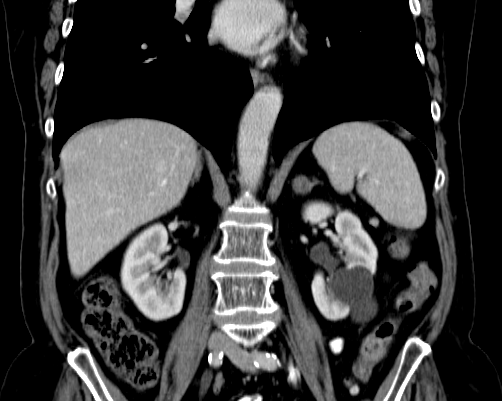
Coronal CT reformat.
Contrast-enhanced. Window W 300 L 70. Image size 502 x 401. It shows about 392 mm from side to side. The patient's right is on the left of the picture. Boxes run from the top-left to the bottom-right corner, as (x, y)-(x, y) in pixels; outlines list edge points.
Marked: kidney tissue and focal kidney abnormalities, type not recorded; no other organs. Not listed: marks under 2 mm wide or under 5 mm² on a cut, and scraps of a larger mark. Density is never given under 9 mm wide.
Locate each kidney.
Right kidney tissue: outline (154, 224) (162, 224) (166, 228) (167, 247) (160, 255) (158, 258) (160, 259) (160, 263) (155, 265) (154, 272) (157, 277) (163, 283) (164, 283) (171, 277) (176, 269) (182, 268) (186, 279) (183, 305) (180, 312) (174, 317) (162, 321) (150, 320) (140, 311) (133, 300) (125, 291) (121, 278) (124, 258) (129, 245) (141, 232). Left kidney tissue: in three parts, outline (311, 203) (325, 203) (327, 205) (330, 205) (332, 208) (331, 216) (323, 222) (313, 225) (309, 223) (304, 219) (303, 213) (306, 206), outline (316, 274) (321, 274) (324, 278) (330, 281) (329, 283) (331, 284) (330, 290) (340, 301) (349, 307) (349, 313) (343, 319) (338, 321) (326, 319) (323, 317) (320, 312) (312, 294) (312, 281) and outline (340, 211) (349, 211) (356, 215) (361, 221) (363, 228) (371, 237) (375, 244) (378, 254) (376, 270) (373, 275) (368, 269) (362, 266) (357, 266) (352, 269) (344, 266) (344, 252) (342, 248) (343, 238) (338, 235) (335, 228) (335, 216).
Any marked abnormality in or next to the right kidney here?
No. No abnormality is recorded in the right kidney on this cut.
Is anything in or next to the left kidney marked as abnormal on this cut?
Yes. Abnormality of the left kidney, lateral lower pole, 49 mm, outline (356, 266) (366, 267) (371, 271) (372, 274) (372, 297) (376, 303) (377, 310) (374, 317) (370, 319) (367, 324) (360, 324) (354, 321) (349, 313) (348, 307) (340, 302) (330, 291) (330, 280) (327, 277) (333, 276) (338, 271) (339, 267) (348, 267) (351, 269); mean about 10 HU, close to water in density, darker than the nearby kidney tissue (about 115 HU).